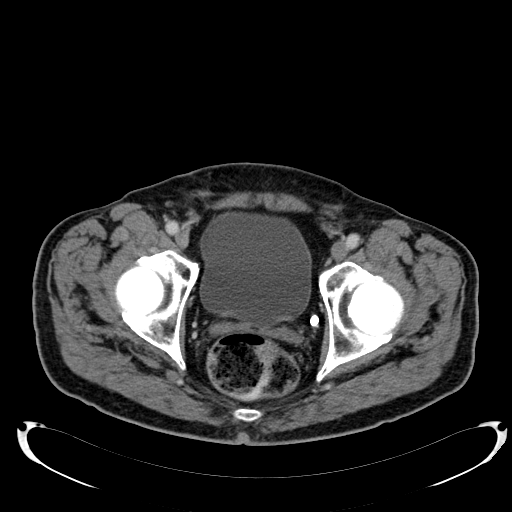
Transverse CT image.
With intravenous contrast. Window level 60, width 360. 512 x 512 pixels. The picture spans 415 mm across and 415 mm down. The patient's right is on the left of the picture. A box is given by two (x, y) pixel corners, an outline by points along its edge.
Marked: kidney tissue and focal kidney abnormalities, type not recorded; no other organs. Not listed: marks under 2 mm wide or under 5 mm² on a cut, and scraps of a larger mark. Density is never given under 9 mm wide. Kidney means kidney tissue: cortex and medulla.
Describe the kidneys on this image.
No kidney is on this slice, which lies about 15 cm below the level of the kidneys.